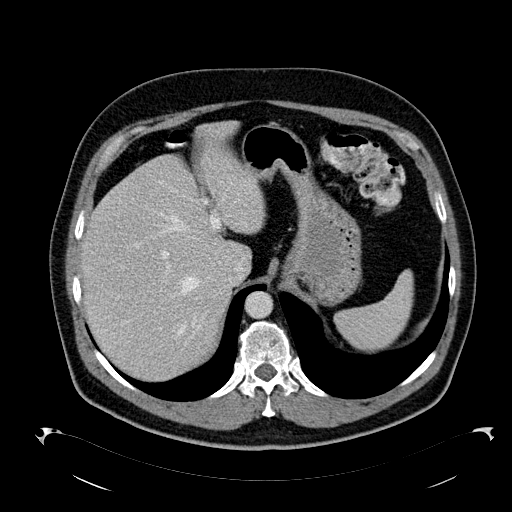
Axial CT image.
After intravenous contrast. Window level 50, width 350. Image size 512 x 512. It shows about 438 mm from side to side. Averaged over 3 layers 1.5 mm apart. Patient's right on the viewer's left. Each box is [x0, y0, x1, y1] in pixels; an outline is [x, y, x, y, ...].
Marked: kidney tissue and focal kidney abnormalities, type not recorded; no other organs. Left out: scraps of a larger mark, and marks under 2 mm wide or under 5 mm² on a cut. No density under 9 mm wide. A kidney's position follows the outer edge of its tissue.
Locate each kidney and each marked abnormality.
The slice lies above the level of the kidneys, by roughly 3 cm; no kidney tissue is cut.